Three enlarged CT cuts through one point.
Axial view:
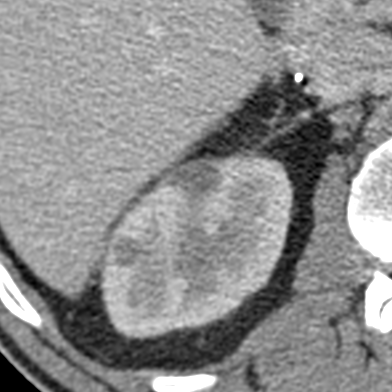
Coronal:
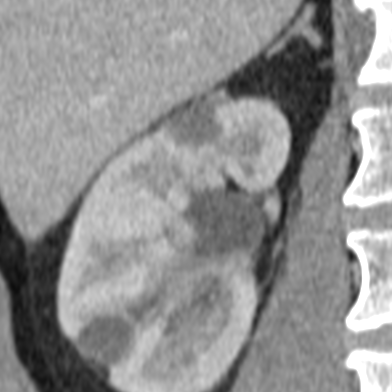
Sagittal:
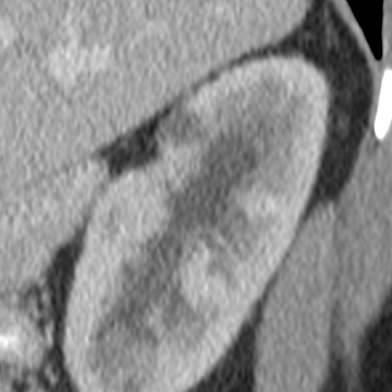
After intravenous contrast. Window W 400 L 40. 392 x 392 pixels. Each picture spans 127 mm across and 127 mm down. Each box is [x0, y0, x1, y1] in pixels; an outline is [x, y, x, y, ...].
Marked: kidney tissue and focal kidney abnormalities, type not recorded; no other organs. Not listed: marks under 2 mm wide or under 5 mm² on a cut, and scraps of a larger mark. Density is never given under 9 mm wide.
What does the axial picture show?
Right kidney tissue: outline [247, 157, 261, 157, 280, 165, 286, 171, 286, 179, 291, 189, 289, 225, 286, 228, 286, 241, 281, 257, 276, 259, 267, 282, 262, 287, 257, 287, 248, 298, 237, 303, 229, 314, 218, 317, 210, 322, 192, 324, 189, 325, 186, 330, 157, 332, 152, 335, 125, 335, 113, 320, 108, 310, 108, 302, 103, 300, 103, 261, 107, 260, 108, 256, 113, 256, 114, 262, 118, 266, 130, 266, 136, 263, 142, 254, 140, 244, 130, 234, 123, 234, 119, 238, 114, 236, 116, 227, 122, 218, 128, 215, 130, 210, 143, 197, 146, 197, 149, 192, 168, 179, 171, 186, 176, 186, 184, 194, 190, 197, 202, 197, 217, 187, 219, 179, 215, 175, 216, 171, 212, 167, 216, 162, 243, 160], cut through its upper pole.
The right kidney has a focal abnormality of 11 by 10 mm, lateral part, outline [122, 234, 131, 234, 140, 243, 140, 248, 142, 250, 142, 255, 140, 257, 140, 260, 137, 263, 134, 263, 131, 266, 117, 266, 114, 263, 113, 260, 113, 245, 114, 242]; average density 50 HU, lower than the kidney tissue beside it (about 100 HU). Focal abnormality of the right kidney, anterior part, 16 by 12 mm, outline [184, 162, 205, 162, 208, 165, 211, 165, 216, 170, 215, 174, 219, 178, 217, 188, 214, 191, 208, 192, 203, 197, 189, 197, 186, 194, 183, 194, 175, 186, 170, 186, 169, 182, 172, 179, 172, 171]; average density 25 HU, lower than the kidney tissue beside it (about 105 HU).
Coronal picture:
Right kidney tissue: outline [244, 99, 272, 101, 283, 112, 289, 133, 289, 150, 283, 172, 276, 180, 272, 189, 261, 197, 250, 196, 243, 187, 235, 183, 228, 174, 197, 175, 195, 177, 190, 202, 193, 238, 190, 247, 191, 257, 189, 259, 197, 265, 219, 262, 233, 254, 239, 254, 251, 260, 252, 297, 250, 325, 246, 338, 236, 353, 226, 374, 210, 391, 121, 391, 110, 381, 108, 370, 120, 360, 128, 346, 130, 334, 126, 324, 111, 318, 99, 318, 84, 330, 81, 336, 81, 347, 77, 348, 65, 334, 60, 321, 59, 295, 61, 267, 65, 249, 72, 236, 81, 207, 98, 176, 125, 148, 133, 145, 141, 138, 150, 136, 158, 128, 165, 126, 169, 126, 173, 137, 185, 146, 202, 146, 211, 141, 219, 129, 219, 120, 215, 110, 229, 101].
Focal abnormality of the right kidney, lateral lower pole, 17 by 16 mm, outline [98, 318, 113, 318, 124, 322, 130, 332, 128, 347, 124, 355, 118, 363, 109, 368, 99, 368, 92, 364, 81, 347, 81, 335, 83, 330]. Focal abnormality of the right kidney, 22 by 14 mm, outline [209, 95, 223, 95, 229, 97, 224, 105, 213, 106, 211, 108, 219, 118, 219, 130, 215, 138, 203, 146, 184, 146, 176, 141, 170, 132, 172, 119, 181, 110, 197, 104, 202, 97].
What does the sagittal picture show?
Right kidney tissue: outline [273, 54, 294, 54, 310, 64, 324, 82, 330, 94, 330, 101, 326, 108, 324, 118, 322, 144, 317, 159, 314, 181, 311, 186, 311, 200, 303, 209, 293, 235, 287, 242, 284, 253, 266, 287, 253, 305, 235, 339, 229, 343, 223, 358, 215, 368, 207, 373, 197, 386, 188, 391, 78, 391, 73, 386, 64, 358, 64, 326, 67, 317, 67, 305, 72, 292, 75, 268, 82, 256, 96, 199, 121, 175, 136, 168, 145, 168, 154, 163, 159, 156, 161, 140, 172, 146, 185, 146, 188, 143, 189, 138, 197, 126, 196, 116, 187, 108, 190, 103, 190, 96, 194, 92, 200, 90, 209, 82, 216, 81, 224, 72, 236, 68, 243, 63, 250, 63, 255, 59].
17 by 12 mm focal abnormality of the right kidney, anterior part, outline [182, 97, 187, 97, 191, 103, 187, 107, 197, 116, 197, 128, 191, 136, 188, 145, 182, 147, 174, 147, 170, 146, 163, 141, 162, 126, 160, 120, 165, 118, 174, 110].
Axial [167, 160, 221, 199], coronal [168, 93, 231, 148] and sagittal [158, 95, 199, 149] show the same focal abnormality: right kidney, anterior part, at the junction of the interpolar region and upper pole, 19 x 12 x 17 mm (transverse x AP x craniocaudal).